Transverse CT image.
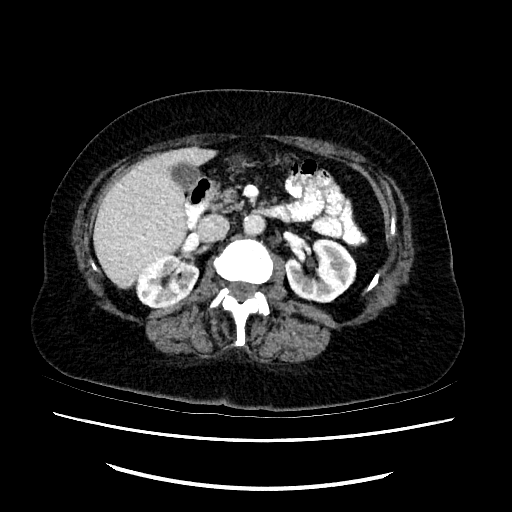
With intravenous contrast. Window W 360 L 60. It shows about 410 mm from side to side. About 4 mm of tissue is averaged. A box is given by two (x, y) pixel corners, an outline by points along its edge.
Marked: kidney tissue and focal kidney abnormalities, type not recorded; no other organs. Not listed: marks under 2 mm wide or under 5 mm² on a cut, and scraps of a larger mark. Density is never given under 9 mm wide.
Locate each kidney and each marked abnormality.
The right renal parenchyma is at (136, 254)-(201, 310). Left kidney (284, 238)-(359, 305), cut through its interpolar region.
No focal abnormality is recorded in either kidney on this cut.